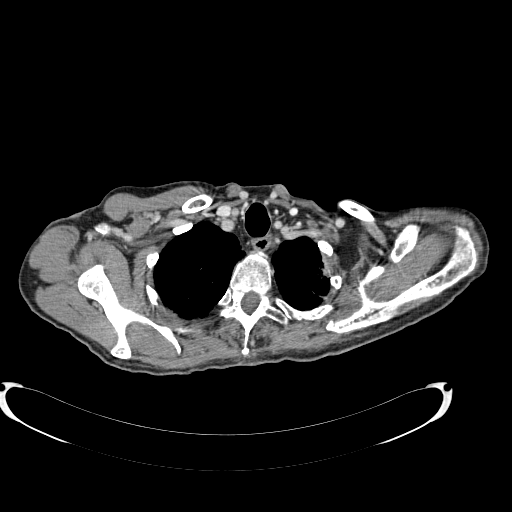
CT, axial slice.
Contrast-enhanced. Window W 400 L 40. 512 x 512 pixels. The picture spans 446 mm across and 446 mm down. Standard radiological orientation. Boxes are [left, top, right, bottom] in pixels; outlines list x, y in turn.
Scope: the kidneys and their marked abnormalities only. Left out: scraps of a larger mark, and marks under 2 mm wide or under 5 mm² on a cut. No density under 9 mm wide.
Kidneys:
This slice is about 27 cm above the level of the kidneys and shows no kidney.